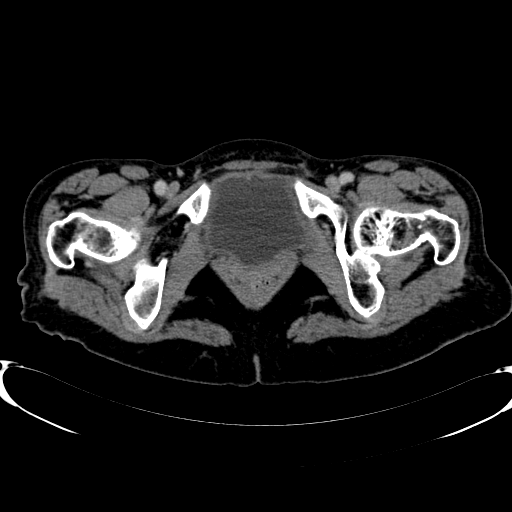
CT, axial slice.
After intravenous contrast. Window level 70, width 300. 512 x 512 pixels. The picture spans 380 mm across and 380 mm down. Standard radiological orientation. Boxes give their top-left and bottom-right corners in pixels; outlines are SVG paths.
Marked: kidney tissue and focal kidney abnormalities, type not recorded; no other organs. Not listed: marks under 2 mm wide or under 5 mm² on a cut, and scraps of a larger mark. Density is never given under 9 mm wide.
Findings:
No kidney is on this slice, which lies about 17 cm below the level of the kidneys.